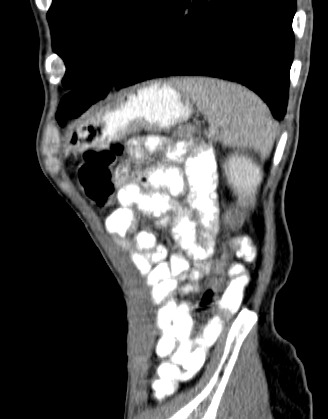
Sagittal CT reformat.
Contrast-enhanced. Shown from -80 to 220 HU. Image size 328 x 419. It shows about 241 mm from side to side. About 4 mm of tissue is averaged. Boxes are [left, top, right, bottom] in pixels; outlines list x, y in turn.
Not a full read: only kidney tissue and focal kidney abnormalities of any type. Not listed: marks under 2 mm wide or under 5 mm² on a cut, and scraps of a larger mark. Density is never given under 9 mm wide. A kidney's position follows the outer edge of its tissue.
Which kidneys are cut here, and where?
Left kidney tissue: outline [232, 155, 245, 155, 260, 164, 263, 179, 260, 185, 257, 198, 252, 206, 248, 206, 239, 196, 237, 196, 233, 192, 226, 180, 225, 163, 228, 158].
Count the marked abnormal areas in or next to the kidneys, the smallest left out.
None.
No focal abnormality is marked in the left kidney on this image.